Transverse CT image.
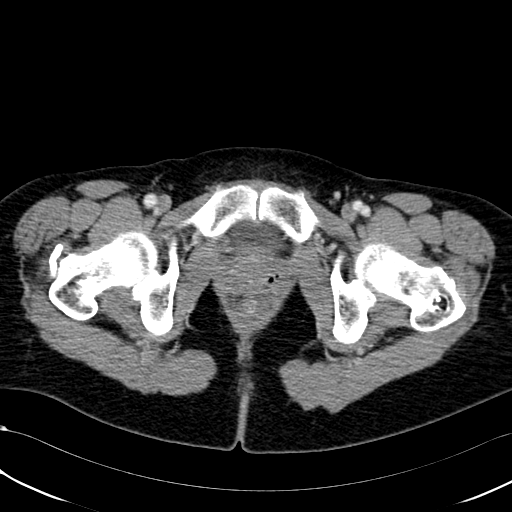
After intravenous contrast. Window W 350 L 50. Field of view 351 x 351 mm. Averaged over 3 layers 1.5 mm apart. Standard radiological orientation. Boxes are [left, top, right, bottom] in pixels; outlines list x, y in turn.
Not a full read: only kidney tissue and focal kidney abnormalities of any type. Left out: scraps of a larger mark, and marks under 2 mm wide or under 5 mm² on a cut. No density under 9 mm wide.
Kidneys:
This slice is roughly 19 cm below the level of the kidneys and shows no kidney.